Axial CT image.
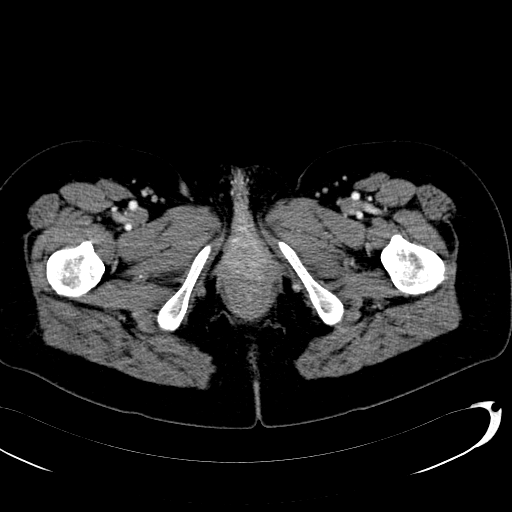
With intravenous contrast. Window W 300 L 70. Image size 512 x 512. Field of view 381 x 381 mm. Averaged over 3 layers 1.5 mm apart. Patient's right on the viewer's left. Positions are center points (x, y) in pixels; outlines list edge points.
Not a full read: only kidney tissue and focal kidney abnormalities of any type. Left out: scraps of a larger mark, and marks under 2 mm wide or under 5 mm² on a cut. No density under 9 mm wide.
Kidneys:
This slice is roughly 20 cm below the level of the kidneys and shows no kidney.